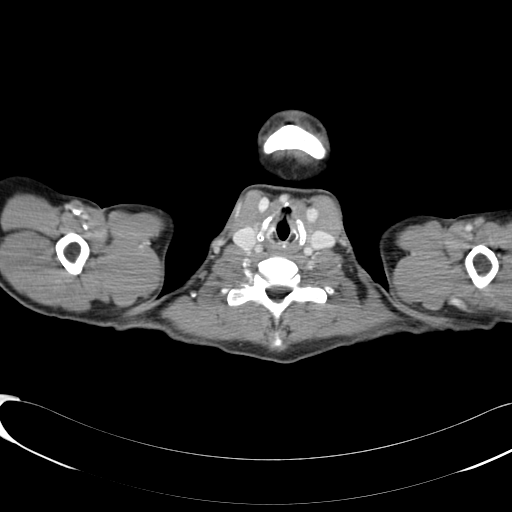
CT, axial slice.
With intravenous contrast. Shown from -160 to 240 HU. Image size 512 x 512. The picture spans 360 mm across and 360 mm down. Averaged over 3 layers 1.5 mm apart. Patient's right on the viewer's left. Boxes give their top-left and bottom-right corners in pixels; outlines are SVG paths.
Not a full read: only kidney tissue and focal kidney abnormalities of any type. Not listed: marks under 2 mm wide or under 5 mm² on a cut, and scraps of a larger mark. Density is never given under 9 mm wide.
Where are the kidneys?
This slice is roughly 27 cm above the level of the kidneys and shows no kidney.
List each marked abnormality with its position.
None.